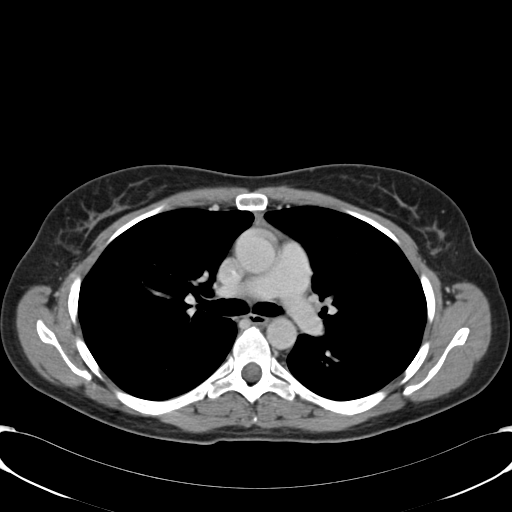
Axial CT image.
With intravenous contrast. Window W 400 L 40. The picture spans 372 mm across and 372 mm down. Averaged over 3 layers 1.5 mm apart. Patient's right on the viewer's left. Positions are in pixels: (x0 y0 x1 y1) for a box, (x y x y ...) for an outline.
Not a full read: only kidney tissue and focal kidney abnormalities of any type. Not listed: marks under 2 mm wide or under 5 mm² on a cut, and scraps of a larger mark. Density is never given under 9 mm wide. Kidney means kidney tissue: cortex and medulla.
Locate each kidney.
This slice is about 12 cm above the level of the kidneys and shows no kidney.
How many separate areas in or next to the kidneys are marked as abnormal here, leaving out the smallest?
None.